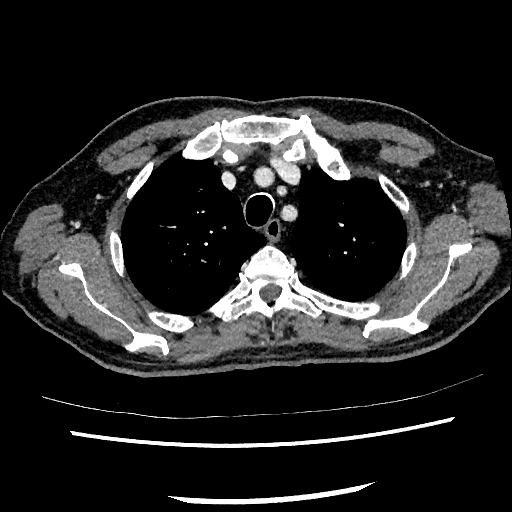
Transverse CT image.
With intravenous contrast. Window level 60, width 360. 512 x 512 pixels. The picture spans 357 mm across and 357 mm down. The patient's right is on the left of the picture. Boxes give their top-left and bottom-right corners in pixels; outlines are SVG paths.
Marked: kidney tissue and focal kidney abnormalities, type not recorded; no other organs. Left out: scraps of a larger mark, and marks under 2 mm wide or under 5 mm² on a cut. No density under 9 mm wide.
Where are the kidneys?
This slice is roughly 21 cm above the level of the kidneys and shows no kidney.
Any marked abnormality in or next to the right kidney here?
No.
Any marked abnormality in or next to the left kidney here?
No.